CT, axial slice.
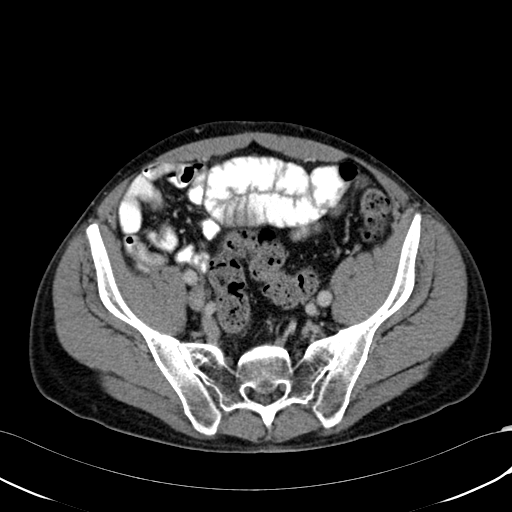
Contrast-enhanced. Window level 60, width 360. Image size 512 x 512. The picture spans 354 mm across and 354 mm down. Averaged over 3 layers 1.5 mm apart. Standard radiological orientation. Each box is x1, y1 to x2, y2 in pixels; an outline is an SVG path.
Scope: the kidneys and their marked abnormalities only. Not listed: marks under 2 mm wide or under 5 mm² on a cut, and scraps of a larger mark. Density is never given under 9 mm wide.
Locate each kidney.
The slice lies below the level of the kidneys, by roughly 9 cm; no kidney tissue is cut.
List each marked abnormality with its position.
None.